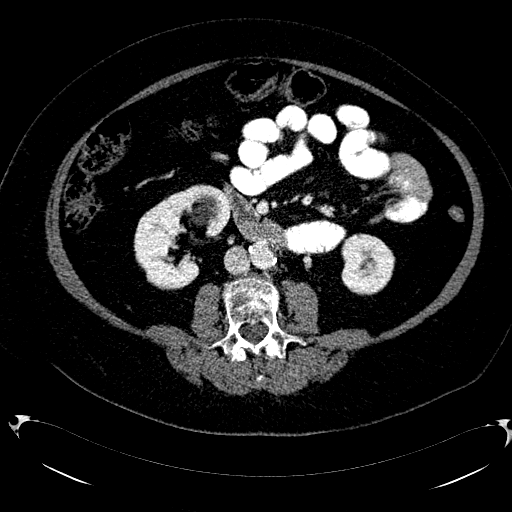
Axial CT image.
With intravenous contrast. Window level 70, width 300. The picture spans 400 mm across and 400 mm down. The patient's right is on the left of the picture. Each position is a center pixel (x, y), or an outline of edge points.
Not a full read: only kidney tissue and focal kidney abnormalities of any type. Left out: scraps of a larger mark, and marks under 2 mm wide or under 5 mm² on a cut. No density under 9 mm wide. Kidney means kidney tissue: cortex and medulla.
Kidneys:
Right kidney tissue: outline (203, 185) (210, 185) (220, 189) (227, 196) (230, 203) (229, 221) (220, 234) (211, 236) (207, 234) (205, 227) (212, 215) (211, 204) (208, 201) (202, 201) (196, 205) (192, 211) (187, 208) (185, 209) (179, 217) (178, 221) (172, 224) (166, 232) (170, 240) (167, 257) (170, 261) (174, 263) (184, 258) (189, 258) (195, 264) (197, 268) (197, 275) (190, 283) (178, 289) (167, 289) (157, 286) (149, 280) (146, 272) (138, 260) (135, 248) (135, 238) (139, 223) (142, 217) (148, 211) (150, 211) (160, 204) (166, 198) (193, 186). Left kidney tissue: outline (362, 234) (369, 234) (370, 236) (379, 238) (392, 251) (394, 256) (394, 269) (389, 282) (379, 292) (371, 294) (361, 294) (351, 291) (344, 284) (342, 278) (344, 265) (346, 264) (346, 260) (344, 259) (343, 255) (344, 243) (352, 236) (360, 237), at the level of its lower pole.
| Finding and side | Description | Size on this cut | Attenuation | Position |
|---|---|---|---|---|
| abnormality, right kidney | anteromedial part | 2.0 x 1.5 cm | about 5 HU inside, near water density, hypodense to the adjacent parenchyma (115 HU) | outline (201, 201) (209, 201) (212, 205) (212, 216) (209, 222) (204, 226) (198, 225) (193, 218) (194, 208) |